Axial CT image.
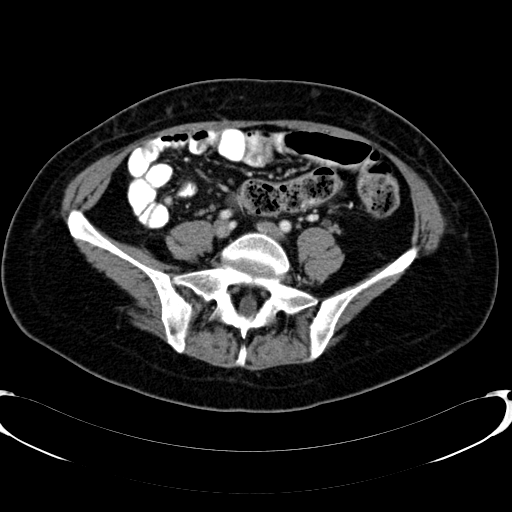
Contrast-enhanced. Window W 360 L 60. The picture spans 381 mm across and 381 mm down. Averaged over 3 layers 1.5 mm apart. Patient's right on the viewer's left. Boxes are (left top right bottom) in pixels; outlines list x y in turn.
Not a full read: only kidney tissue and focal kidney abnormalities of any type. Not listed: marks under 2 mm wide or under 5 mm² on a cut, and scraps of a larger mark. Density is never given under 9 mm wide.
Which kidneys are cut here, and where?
The slice lies below the level of the kidneys, by about 5 cm; no kidney tissue is cut.
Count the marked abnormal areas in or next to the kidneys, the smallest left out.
None.